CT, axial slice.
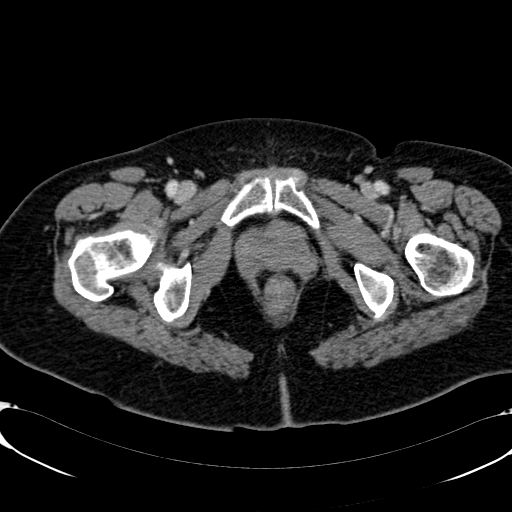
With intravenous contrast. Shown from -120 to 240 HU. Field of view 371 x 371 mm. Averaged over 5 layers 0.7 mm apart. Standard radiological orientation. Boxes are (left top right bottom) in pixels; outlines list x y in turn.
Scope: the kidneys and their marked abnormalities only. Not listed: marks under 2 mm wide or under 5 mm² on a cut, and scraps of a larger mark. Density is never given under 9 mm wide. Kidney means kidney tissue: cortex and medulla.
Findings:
No kidney is on this slice, which lies roughly 19 cm below the level of the kidneys.